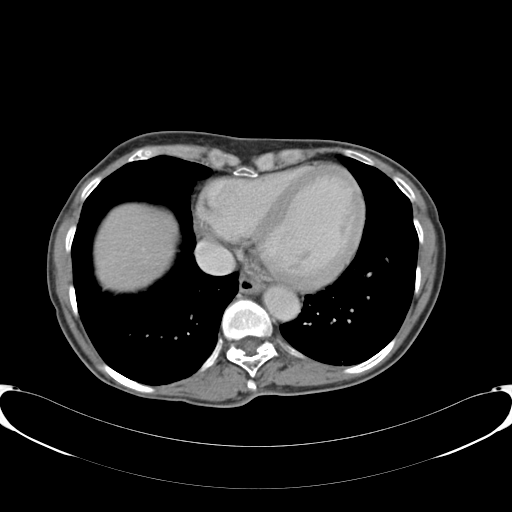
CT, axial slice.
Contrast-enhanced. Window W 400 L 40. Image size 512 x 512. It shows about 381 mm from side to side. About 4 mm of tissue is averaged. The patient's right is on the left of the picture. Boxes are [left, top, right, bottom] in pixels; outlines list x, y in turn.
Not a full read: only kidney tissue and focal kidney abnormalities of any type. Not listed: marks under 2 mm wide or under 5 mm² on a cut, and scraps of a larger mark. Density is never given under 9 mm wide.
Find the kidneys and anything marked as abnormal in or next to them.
No kidney is on this slice, which lies about 6 cm above the level of the kidneys.